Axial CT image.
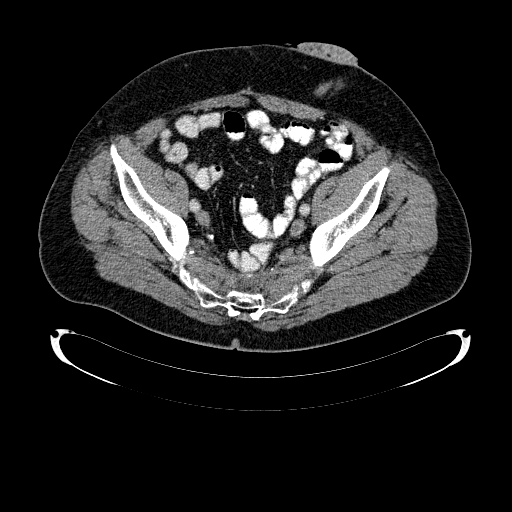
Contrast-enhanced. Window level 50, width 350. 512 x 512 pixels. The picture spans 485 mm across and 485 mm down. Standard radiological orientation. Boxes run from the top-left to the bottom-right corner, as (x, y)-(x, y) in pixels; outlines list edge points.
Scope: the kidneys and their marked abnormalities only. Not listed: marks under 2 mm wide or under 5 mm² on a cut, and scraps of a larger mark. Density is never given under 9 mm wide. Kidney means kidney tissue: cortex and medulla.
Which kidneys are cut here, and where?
No kidney is on this slice, which lies roughly 10 cm below the level of the kidneys.
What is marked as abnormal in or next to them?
None.